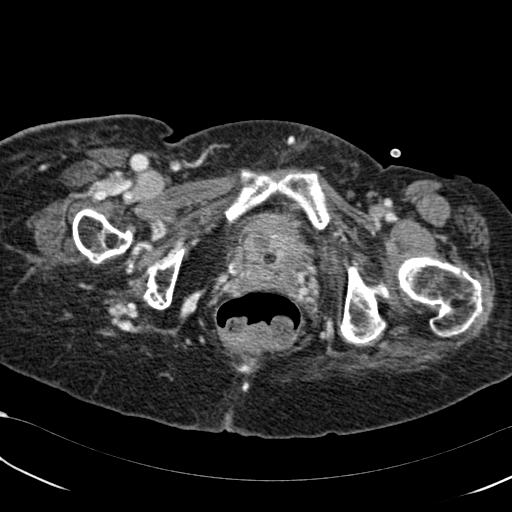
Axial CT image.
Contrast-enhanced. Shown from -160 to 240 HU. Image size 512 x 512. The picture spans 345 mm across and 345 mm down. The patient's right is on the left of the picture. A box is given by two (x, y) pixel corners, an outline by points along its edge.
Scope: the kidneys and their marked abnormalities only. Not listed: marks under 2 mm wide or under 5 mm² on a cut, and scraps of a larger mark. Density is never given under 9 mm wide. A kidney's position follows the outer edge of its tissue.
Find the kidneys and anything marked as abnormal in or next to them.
No kidney is on this slice, which lies roughly 20 cm below the level of the kidney.